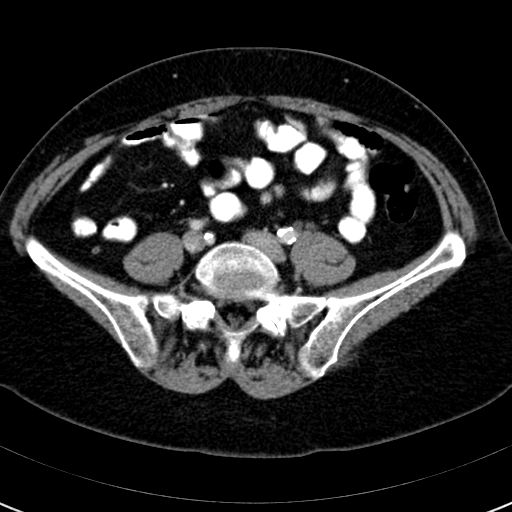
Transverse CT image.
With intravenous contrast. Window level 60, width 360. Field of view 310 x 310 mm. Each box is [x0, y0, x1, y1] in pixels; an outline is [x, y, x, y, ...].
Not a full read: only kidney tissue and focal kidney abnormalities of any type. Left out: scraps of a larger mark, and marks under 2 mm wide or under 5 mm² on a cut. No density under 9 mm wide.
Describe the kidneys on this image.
No kidney is on this slice, which lies about 8 cm below the level of the kidneys.